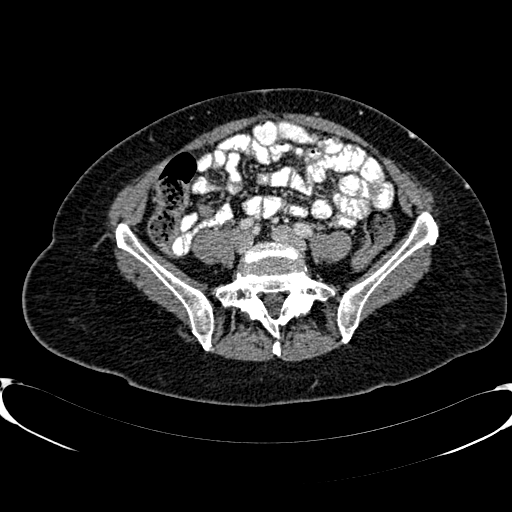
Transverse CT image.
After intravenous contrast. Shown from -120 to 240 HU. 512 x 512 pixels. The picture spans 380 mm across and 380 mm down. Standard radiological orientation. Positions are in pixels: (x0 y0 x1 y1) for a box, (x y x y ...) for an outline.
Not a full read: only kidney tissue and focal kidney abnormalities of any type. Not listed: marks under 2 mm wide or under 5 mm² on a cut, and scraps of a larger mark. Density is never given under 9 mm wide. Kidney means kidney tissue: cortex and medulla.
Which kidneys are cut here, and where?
The slice lies below the level of the kidneys, by roughly 6 cm; no kidney tissue is cut.
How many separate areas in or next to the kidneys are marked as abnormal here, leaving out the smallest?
None.